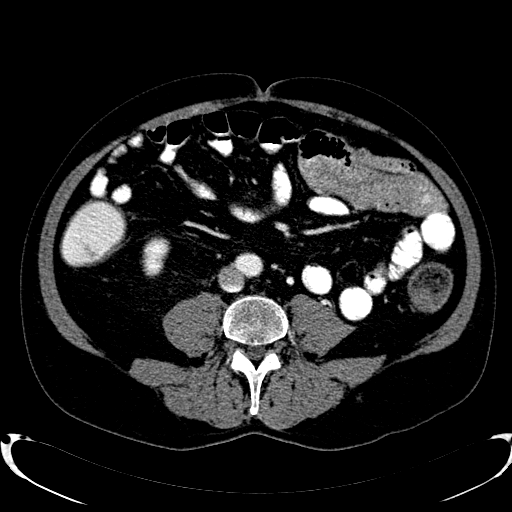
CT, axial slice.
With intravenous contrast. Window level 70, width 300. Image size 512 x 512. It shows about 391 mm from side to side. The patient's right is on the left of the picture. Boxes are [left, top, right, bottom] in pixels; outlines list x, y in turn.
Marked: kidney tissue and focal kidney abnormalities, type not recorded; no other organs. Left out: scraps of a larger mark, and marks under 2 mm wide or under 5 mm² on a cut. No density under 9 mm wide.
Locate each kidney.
The right renal parenchyma is at [139, 235, 174, 278], cut through its lower pole. No left kidney on this image.
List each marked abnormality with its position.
None to list on this cut.